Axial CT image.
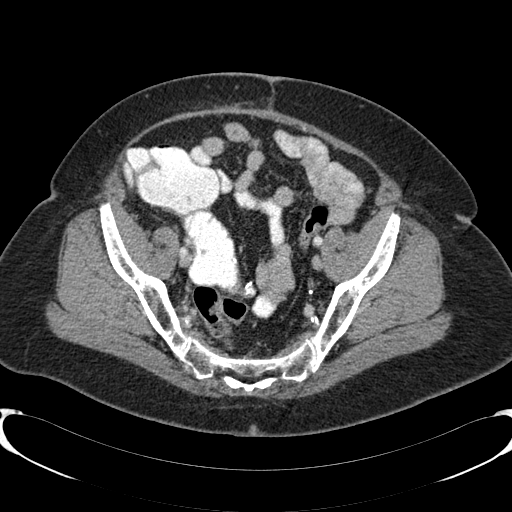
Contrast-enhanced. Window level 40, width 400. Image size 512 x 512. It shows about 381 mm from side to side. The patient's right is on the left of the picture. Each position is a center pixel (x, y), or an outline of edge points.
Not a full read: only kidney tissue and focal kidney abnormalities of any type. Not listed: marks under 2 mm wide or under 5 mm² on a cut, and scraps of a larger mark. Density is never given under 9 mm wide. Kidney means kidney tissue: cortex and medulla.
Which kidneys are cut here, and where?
This slice is about 10 cm below the level of the kidneys and shows no kidney.
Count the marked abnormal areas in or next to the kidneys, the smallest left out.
None.